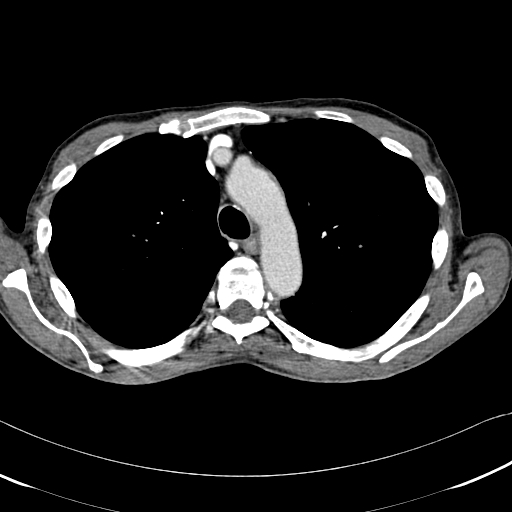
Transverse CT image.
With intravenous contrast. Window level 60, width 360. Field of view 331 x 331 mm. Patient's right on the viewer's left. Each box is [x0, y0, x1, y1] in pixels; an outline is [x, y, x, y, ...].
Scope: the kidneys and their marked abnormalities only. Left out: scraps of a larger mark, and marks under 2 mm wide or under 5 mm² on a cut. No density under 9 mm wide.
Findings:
No kidney is on this slice, which lies roughly 16 cm above the level of the kidneys.